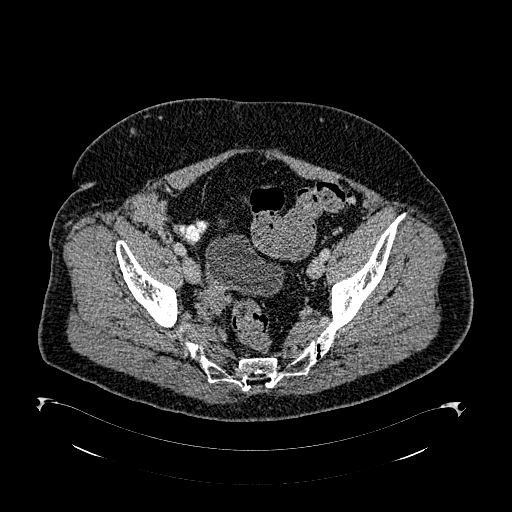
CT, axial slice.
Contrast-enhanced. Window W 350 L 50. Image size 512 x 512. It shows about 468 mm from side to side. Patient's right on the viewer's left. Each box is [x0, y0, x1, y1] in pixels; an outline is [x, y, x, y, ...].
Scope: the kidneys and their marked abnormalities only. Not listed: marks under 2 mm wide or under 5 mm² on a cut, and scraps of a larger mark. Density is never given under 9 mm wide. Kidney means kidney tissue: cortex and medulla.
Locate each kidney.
The slice lies below the level of the kidneys, by roughly 16 cm; no kidney tissue is cut.
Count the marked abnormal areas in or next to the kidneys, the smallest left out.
None.